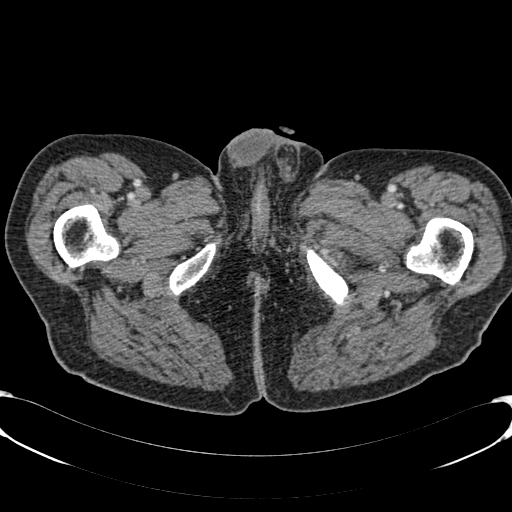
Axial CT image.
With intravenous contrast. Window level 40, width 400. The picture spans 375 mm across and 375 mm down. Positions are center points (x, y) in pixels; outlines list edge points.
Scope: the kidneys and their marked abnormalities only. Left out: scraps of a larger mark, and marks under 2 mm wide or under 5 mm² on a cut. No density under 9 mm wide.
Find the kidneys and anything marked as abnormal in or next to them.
No kidney is on this slice, which lies roughly 24 cm below the level of the kidneys.